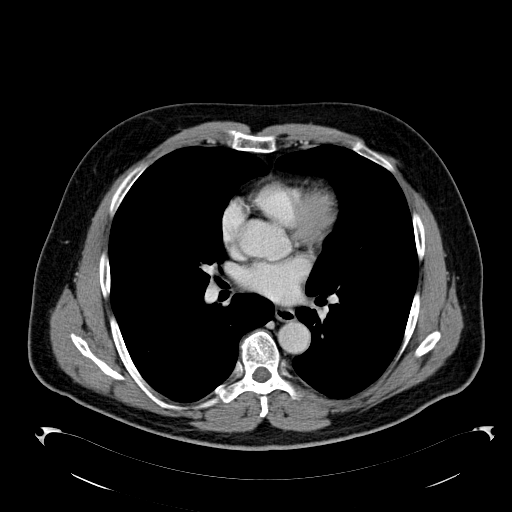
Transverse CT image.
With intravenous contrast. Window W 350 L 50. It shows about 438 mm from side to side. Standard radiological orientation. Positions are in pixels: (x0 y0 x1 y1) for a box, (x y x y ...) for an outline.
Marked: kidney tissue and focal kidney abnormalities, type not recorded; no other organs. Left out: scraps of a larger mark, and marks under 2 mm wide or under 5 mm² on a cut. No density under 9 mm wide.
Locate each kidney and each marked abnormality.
No kidney is on this slice, which lies roughly 14 cm above the level of the kidneys.